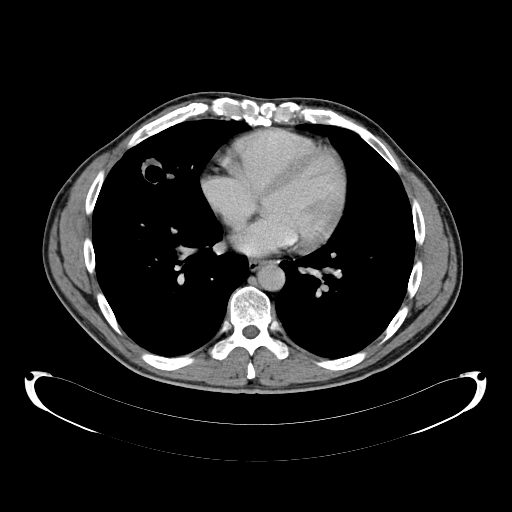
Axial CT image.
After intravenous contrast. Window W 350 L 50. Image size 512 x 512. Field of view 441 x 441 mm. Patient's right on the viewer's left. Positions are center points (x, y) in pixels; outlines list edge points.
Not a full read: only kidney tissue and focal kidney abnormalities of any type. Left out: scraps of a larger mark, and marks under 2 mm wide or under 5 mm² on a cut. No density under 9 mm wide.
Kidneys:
The slice lies above the level of the kidneys, by roughly 11 cm; no kidney tissue is cut.